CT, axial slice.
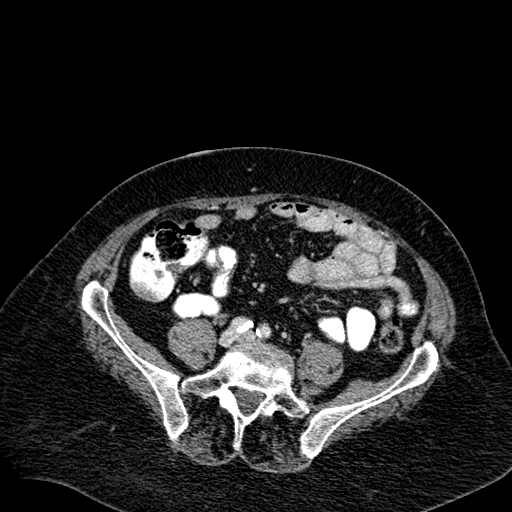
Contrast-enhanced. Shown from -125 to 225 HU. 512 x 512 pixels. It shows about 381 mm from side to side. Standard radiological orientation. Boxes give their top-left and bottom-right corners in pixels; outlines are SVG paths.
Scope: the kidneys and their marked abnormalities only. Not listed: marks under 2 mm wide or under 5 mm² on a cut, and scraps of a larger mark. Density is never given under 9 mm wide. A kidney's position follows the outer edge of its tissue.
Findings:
No kidney is on this slice, which lies roughly 4 cm below the level of the kidneys.